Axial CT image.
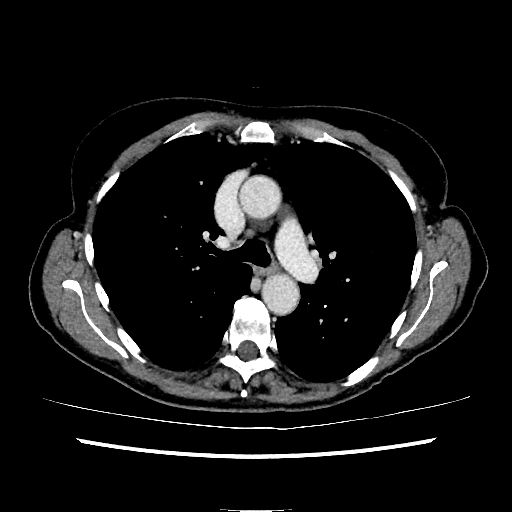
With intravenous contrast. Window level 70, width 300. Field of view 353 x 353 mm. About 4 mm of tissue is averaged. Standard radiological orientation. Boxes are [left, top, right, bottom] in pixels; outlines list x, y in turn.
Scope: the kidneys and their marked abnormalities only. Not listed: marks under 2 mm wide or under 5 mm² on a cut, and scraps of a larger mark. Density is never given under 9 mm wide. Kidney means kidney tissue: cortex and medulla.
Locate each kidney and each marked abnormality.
No kidney is on this slice, which lies about 16 cm above the level of the kidneys.